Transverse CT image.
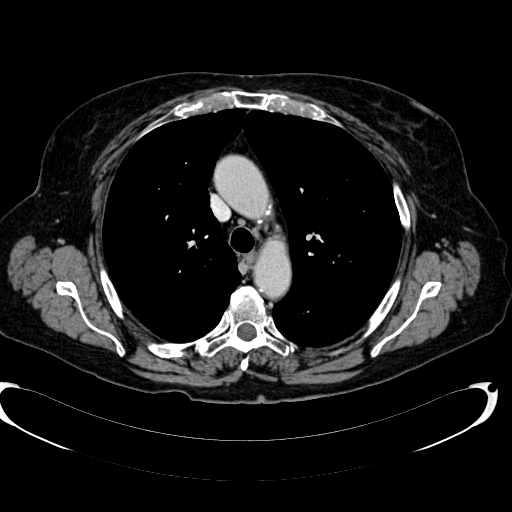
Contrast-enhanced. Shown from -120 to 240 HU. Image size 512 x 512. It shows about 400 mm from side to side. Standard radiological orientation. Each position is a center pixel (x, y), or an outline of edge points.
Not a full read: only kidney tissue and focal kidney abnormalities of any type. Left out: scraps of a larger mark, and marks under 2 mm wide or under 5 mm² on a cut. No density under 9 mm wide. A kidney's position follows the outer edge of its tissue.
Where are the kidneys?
The slice lies above the level of the kidneys, by about 21 cm; no kidney tissue is cut.
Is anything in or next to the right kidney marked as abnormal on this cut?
No.
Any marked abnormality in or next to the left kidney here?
No.